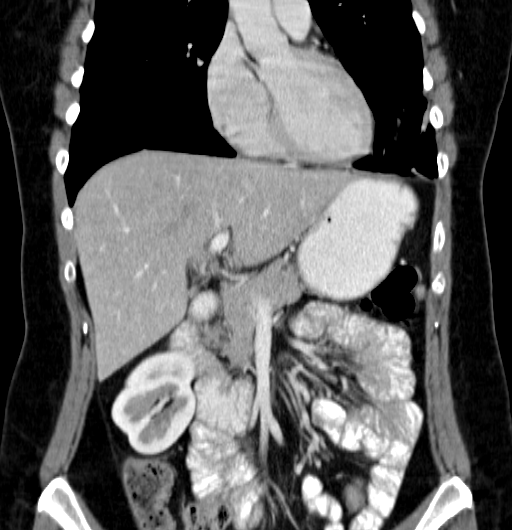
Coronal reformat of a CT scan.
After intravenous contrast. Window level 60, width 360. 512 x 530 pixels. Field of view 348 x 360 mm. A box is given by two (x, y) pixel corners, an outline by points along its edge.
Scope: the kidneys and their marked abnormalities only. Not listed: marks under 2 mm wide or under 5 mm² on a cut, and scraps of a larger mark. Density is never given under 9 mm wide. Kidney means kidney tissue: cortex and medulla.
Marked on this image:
The right renal parenchyma is at (110, 351)-(197, 457). No left kidney on this image.
The right kidney shows no marked focal abnormality here.